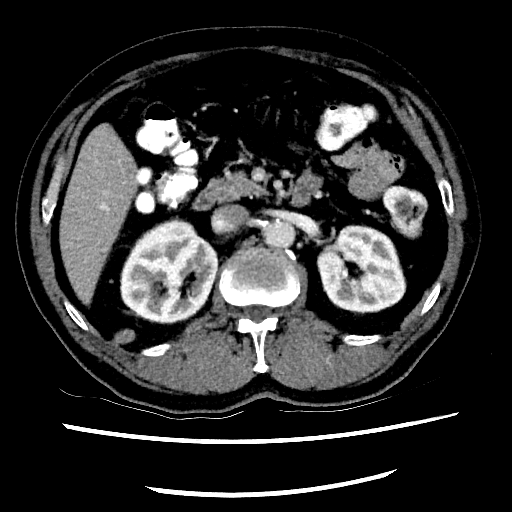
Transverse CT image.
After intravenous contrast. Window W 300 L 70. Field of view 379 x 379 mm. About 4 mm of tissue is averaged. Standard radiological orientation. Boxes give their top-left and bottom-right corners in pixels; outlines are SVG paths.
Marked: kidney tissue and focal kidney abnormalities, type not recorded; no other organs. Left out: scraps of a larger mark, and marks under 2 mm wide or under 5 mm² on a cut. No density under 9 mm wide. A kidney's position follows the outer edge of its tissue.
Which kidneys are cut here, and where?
Right kidney tissue: outline M171 221H181L188 223L193 228L196 234L200 238L205 240L213 248L216 253L218 266L215 280L212 284L207 300L204 304L193 315L185 320H178L176 322L170 323H161L155 322L153 320H148L145 317L136 315L124 302L122 298V273L127 259L130 256L136 244L147 233L156 227Z. Left kidney tissue: outline M347 226H365L374 228L375 230L382 232L392 240L394 248L396 249L397 256L399 257L400 266L403 270L405 278L404 295L396 304L391 305L388 308L382 309L381 311L355 312L350 311L349 309L338 307L337 305L332 303L330 298L328 297L326 291L324 290L322 277L320 276L319 264L317 263L319 261L320 254L326 250H333L335 248V240L338 239L340 230Z.
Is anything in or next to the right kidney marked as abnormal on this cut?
None to list on this cut.
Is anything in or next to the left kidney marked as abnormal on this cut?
No. No focal lesion is recorded in the left kidney on this cut.